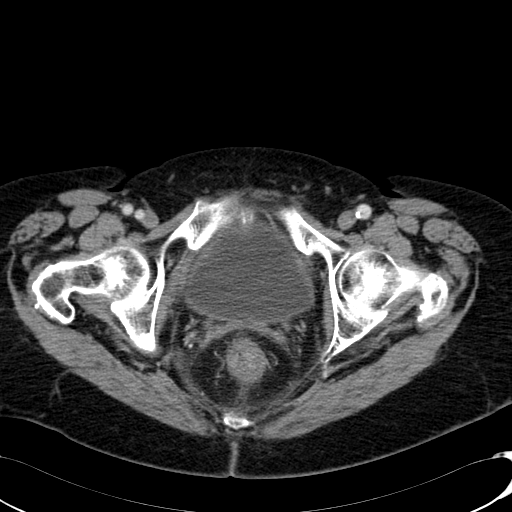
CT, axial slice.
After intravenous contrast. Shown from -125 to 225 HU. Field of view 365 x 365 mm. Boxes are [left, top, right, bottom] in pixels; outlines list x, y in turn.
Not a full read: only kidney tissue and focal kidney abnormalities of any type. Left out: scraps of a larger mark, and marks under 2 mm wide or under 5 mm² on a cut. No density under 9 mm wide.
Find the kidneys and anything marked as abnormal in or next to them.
No kidney is on this slice, which lies roughly 15 cm below the level of the kidneys.